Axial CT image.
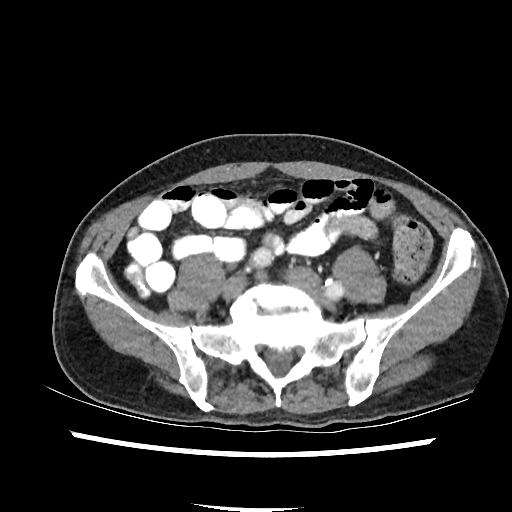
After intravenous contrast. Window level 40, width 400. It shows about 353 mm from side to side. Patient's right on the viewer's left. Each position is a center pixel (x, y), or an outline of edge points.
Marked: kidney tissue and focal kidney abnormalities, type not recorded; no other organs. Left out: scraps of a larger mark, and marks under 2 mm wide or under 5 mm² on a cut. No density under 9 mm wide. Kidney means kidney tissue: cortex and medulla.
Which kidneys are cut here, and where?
No kidney is on this slice, which lies about 8 cm below the level of the kidneys.
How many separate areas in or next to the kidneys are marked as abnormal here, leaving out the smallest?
None.